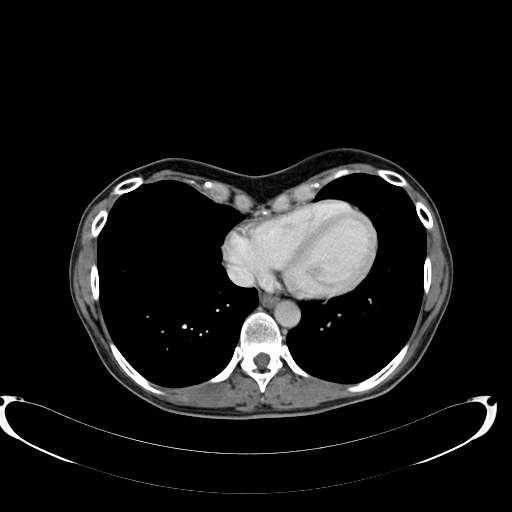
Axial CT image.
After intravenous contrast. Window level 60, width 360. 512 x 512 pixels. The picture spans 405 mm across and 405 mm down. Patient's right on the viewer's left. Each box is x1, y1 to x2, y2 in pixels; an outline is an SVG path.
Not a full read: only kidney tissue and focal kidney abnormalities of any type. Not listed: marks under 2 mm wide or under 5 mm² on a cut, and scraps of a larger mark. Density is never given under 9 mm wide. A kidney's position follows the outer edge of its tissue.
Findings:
This slice is about 7 cm above the level of the kidney and shows no kidney.